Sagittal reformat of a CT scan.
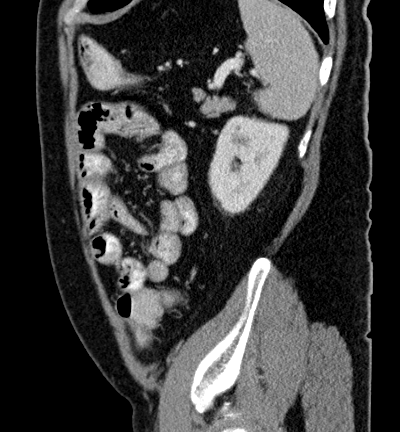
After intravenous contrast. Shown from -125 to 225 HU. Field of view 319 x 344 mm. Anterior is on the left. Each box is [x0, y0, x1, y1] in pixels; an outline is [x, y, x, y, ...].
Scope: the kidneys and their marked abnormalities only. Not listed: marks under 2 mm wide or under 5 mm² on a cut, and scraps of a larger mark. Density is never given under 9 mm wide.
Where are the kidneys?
Left kidney tissue: outline [237, 116, 267, 121, 283, 127, 287, 129, 288, 137, 285, 139, 285, 144, 282, 153, 272, 175, 258, 196, 247, 209, 239, 213, 231, 213, 226, 212, 214, 196, 210, 187, 209, 172, 217, 148, 218, 140, 228, 121].
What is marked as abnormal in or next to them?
The left kidney shows no marked focal abnormality here.